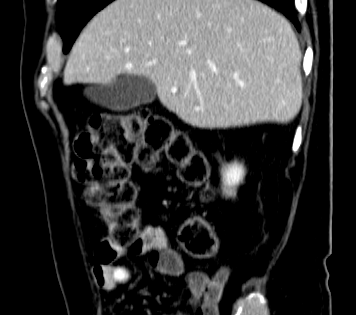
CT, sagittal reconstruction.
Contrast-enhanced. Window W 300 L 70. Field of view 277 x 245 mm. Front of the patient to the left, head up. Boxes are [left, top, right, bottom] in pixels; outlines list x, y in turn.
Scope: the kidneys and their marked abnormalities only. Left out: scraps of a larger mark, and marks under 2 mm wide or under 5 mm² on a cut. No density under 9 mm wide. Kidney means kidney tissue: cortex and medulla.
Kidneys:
Right kidney tissue: outline [234, 162, 239, 162, 245, 168, 245, 172, 243, 176, 243, 181, 234, 188, 233, 193, 224, 193, 223, 192, 224, 185, 222, 183, 222, 176, 224, 174, 224, 169, 227, 168].